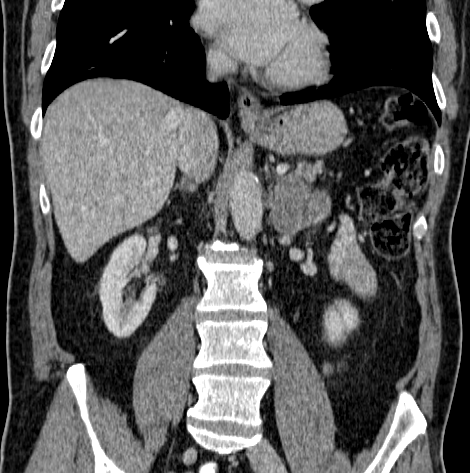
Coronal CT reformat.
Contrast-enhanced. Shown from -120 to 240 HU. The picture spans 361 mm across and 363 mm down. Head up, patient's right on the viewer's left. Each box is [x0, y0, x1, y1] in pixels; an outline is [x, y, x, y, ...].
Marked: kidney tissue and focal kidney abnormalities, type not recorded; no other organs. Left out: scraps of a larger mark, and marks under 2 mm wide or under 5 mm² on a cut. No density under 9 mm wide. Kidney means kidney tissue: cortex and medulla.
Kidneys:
Right kidney [97, 233, 158, 340]. Left kidney [324, 301, 360, 346].
No focal abnormality is marked in either kidney on this image.